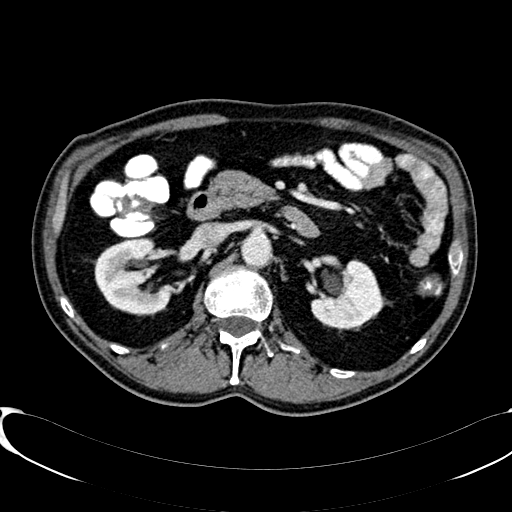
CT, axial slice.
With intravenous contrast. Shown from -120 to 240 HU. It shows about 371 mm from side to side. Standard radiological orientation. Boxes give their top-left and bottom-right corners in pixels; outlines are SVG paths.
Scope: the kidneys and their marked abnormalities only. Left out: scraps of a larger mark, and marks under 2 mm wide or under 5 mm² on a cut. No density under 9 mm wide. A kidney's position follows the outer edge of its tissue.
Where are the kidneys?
The right renal parenchyma is at x1=93 y1=237 x2=175 y2=317, cut through its interpolar region. Left kidney x1=310 y1=257 x2=384 y2=330, at the level of its interpolar region.
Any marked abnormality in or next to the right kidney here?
No. No focal lesion is recorded in the right kidney on this cut.
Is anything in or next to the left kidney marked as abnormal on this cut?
No. The left kidney shows no marked focal lesion here.